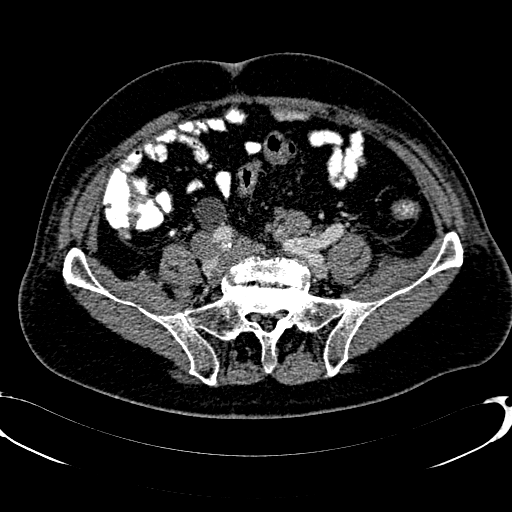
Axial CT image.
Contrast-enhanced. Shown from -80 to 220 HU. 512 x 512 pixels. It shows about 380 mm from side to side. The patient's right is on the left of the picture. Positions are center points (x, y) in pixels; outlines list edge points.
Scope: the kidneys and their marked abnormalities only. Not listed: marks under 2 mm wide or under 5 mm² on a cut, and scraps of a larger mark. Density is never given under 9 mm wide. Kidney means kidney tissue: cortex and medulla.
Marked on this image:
This slice is about 6 cm below the level of the kidneys and shows no kidney.